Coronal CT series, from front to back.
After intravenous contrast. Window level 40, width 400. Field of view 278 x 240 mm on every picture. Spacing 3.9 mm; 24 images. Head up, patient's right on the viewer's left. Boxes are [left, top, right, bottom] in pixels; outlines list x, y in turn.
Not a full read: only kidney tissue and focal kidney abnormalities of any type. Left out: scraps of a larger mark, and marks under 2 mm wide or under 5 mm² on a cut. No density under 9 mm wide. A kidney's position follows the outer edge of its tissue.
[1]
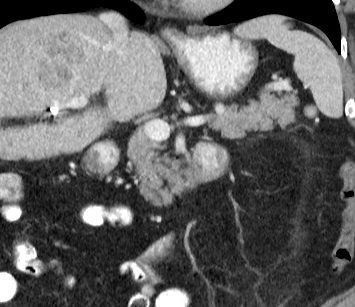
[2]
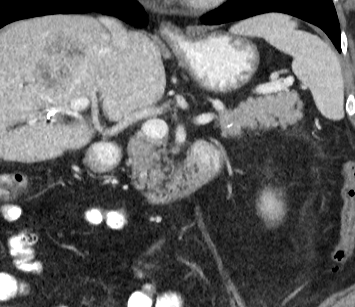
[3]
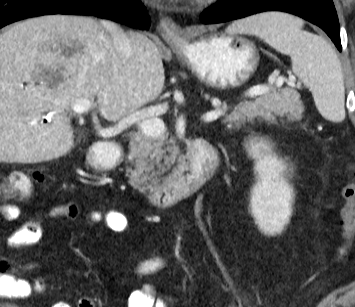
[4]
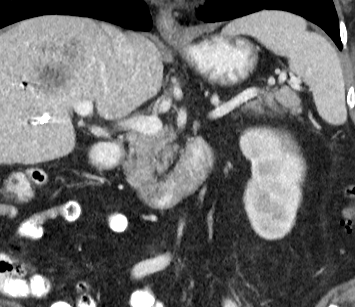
The left kidney comes into view on image 2. Image 3: left kidney [248, 137, 293, 236]. Images 1 to 4: no abnormality recorded.
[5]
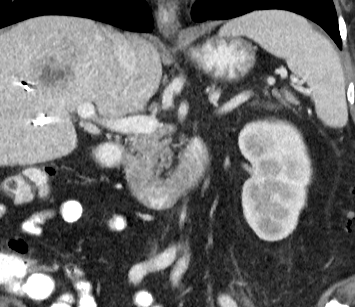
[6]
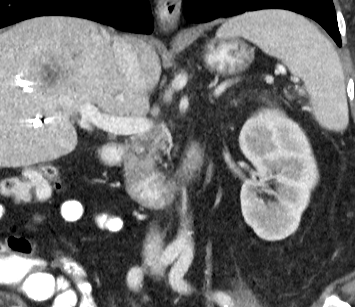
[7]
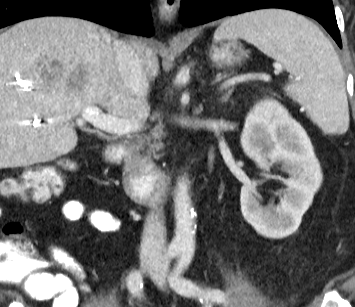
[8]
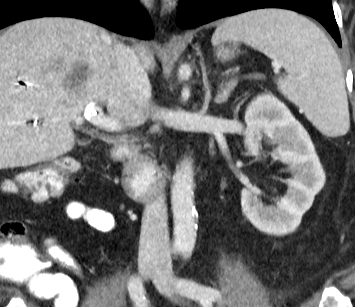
On image 5, left kidney [237, 120, 312, 243]. Images 5 to 8: no abnormality recorded.
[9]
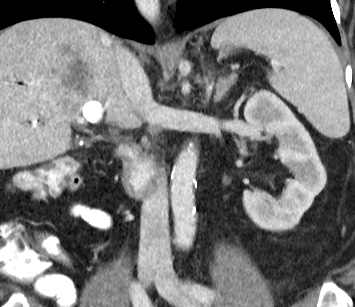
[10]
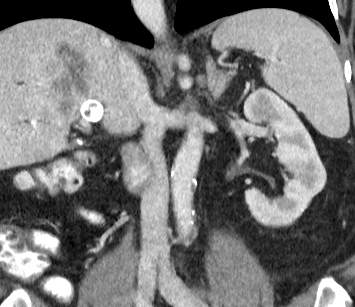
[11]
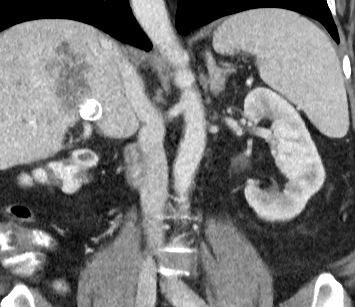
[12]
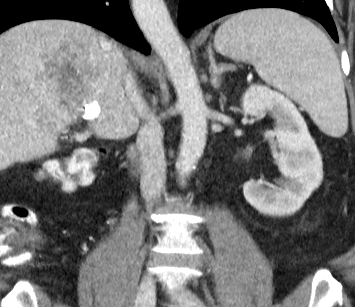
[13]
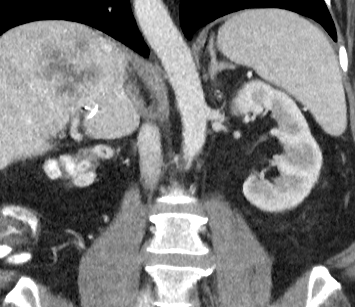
Image 9: left kidney [242, 90, 328, 232]. Images 9 to 13: no abnormality recorded.
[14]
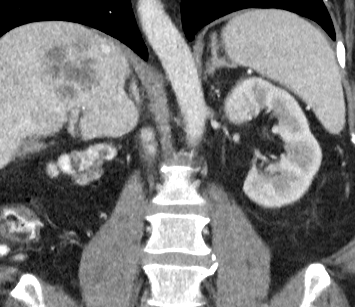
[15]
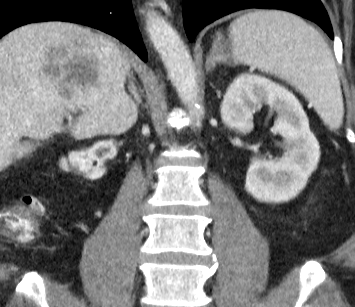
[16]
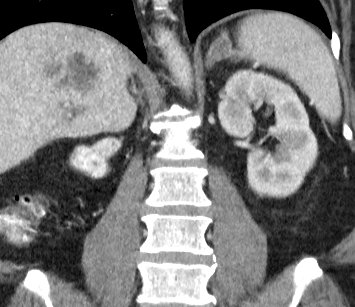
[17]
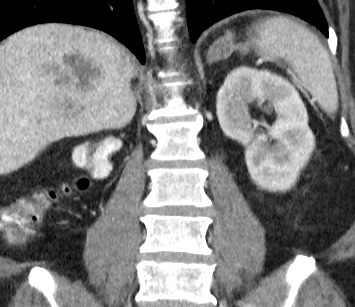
On image 14, left kidney [225, 76, 323, 208]. Images 14 to 17: no abnormality recorded.
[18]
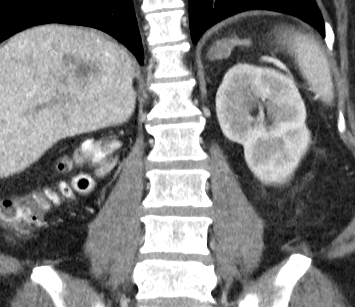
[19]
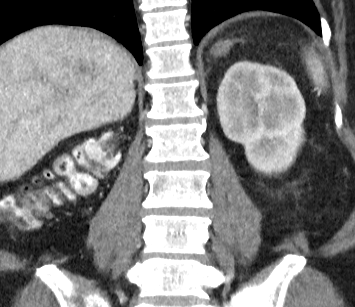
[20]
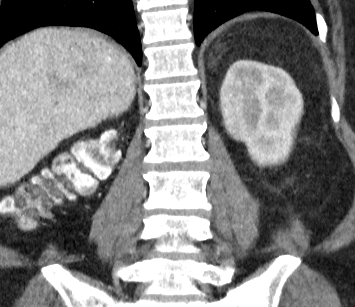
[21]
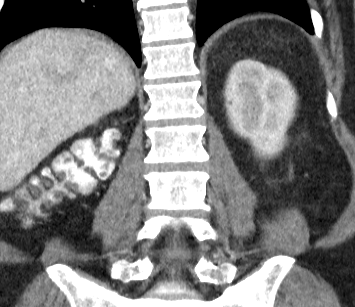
Image 19: left kidney [216, 60, 306, 174]. Images 18 to 21: no abnormality recorded.
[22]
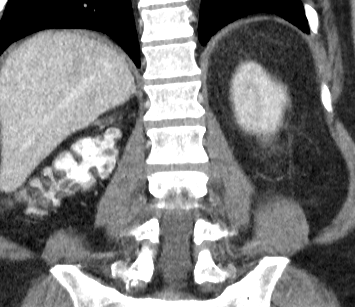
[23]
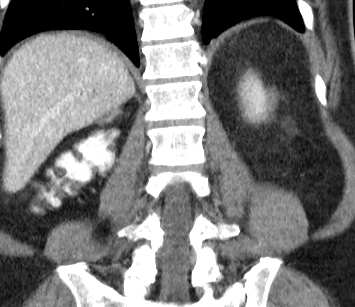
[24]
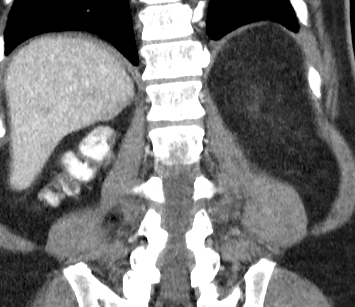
No abnormality is marked on images 22 to 24. Left kidney: last seen on image 23.
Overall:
The right renal fossa holds no kidney.
The left kidney measures about 15.5 cm from pole to pole (tissue volume about 280 mL), with no marked abnormalities.